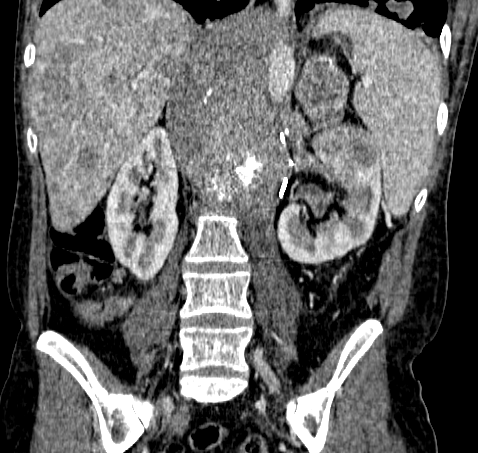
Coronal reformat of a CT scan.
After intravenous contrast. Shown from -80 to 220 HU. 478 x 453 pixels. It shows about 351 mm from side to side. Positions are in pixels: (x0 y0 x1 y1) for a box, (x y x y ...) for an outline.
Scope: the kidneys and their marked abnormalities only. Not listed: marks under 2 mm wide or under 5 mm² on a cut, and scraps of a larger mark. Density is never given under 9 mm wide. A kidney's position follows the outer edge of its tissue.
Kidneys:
Right kidney tissue: (105 125 180 282). The left renal parenchyma is at (276 125 383 265).
No lesion is recorded in either kidney on this cut.